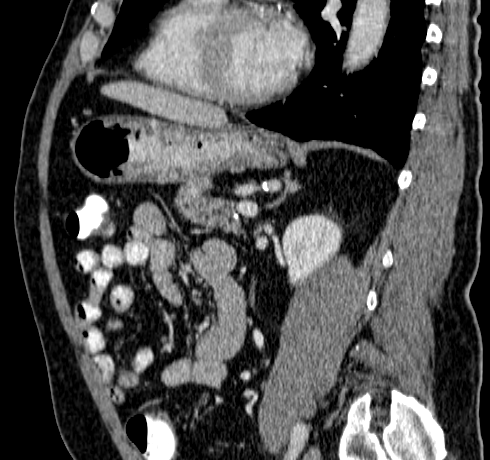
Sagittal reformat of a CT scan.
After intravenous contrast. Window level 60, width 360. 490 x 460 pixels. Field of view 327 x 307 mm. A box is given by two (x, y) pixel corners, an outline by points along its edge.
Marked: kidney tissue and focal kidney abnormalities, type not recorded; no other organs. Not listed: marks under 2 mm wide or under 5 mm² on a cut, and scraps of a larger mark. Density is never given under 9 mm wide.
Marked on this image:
Left kidney tissue: (282, 214)-(341, 289).
No abnormality is recorded in the left kidney on this cut.